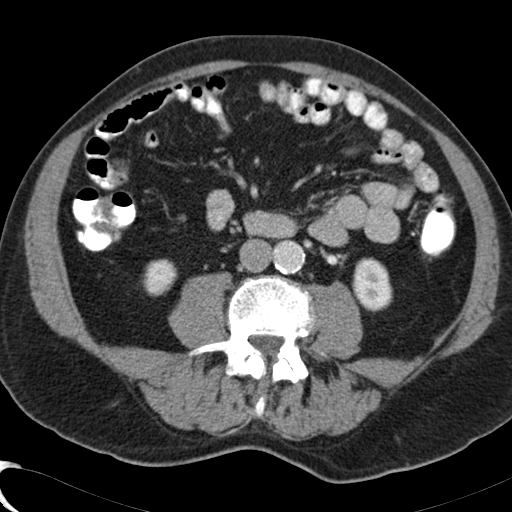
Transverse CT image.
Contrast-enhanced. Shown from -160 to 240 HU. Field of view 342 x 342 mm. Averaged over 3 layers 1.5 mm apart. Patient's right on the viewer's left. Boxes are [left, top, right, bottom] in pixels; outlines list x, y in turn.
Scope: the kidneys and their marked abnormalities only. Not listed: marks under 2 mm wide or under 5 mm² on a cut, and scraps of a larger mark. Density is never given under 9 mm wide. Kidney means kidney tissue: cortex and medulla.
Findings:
Right kidney tissue: outline [162, 259, 169, 260, 170, 262, 174, 263, 175, 268, 177, 269, 177, 277, 175, 278, 172, 286, 165, 293, 163, 293, 162, 295, 151, 295, 148, 292, 147, 288, 145, 287, 144, 283, 145, 271, 147, 270, 148, 265, 151, 262, 155, 262, 156, 260], at the level of its lower third. Left kidney tissue: outline [362, 259, 377, 260, 378, 262, 382, 263, 385, 266, 386, 270, 388, 271, 389, 282, 391, 283, 392, 287, 392, 299, 391, 302, 385, 308, 381, 308, 380, 310, 368, 310, 356, 298, 355, 290, 353, 289, 353, 277, 355, 276, 356, 265, 358, 264, 359, 260], at the level of its lower third.
No lesion is recorded in the right kidney on this cut.